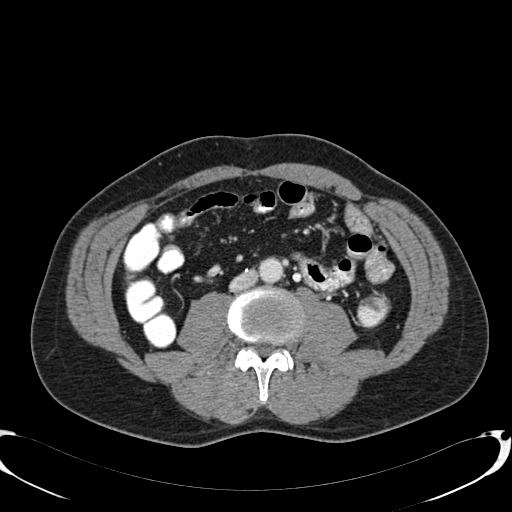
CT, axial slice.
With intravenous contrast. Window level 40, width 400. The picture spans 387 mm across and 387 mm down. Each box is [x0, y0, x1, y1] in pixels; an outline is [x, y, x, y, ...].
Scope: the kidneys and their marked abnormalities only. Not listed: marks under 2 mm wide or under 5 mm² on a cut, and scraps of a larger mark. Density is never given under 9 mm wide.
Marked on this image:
This slice is about 3 cm below the level of the kidney and shows no kidney.